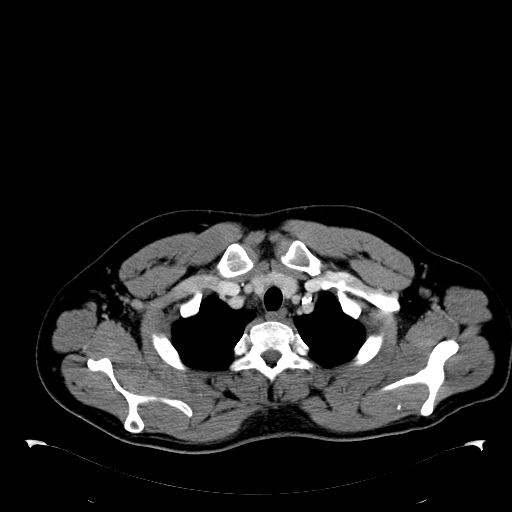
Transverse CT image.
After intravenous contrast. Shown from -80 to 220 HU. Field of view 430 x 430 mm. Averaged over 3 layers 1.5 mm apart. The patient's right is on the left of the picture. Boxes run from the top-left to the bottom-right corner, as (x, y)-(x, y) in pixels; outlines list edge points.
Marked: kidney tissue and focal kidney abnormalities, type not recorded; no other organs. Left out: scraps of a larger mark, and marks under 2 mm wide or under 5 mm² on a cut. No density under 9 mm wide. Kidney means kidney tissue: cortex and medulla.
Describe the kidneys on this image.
The slice lies above the level of the kidneys, by roughly 25 cm; no kidney tissue is cut.